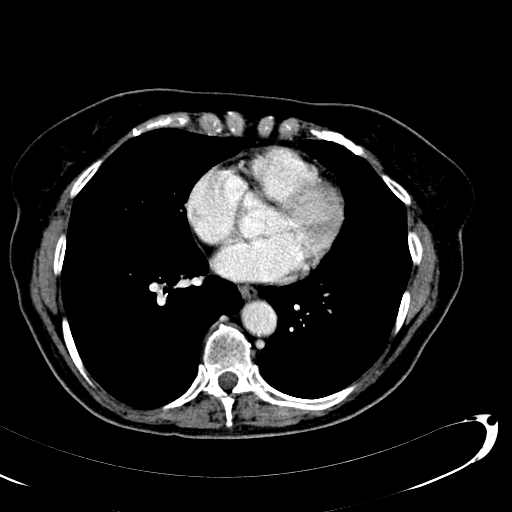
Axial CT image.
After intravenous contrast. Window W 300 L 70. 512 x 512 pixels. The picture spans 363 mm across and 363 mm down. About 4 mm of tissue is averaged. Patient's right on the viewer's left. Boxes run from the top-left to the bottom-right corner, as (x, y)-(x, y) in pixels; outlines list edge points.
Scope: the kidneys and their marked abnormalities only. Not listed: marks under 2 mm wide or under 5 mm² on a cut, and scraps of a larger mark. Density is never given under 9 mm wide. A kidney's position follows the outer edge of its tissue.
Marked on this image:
No kidney is on this slice, which lies roughly 9 cm above the level of the kidneys.